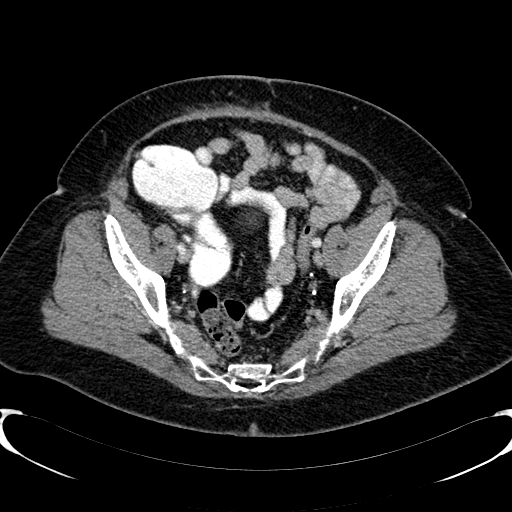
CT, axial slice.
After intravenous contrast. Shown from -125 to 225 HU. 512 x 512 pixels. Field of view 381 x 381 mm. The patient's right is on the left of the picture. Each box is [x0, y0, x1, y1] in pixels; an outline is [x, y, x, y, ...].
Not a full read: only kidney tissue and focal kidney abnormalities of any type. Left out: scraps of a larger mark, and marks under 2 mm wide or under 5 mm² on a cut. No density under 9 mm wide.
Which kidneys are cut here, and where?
This slice is about 11 cm below the level of the kidneys and shows no kidney.
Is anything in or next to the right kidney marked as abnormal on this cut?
No.
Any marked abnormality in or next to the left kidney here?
No.